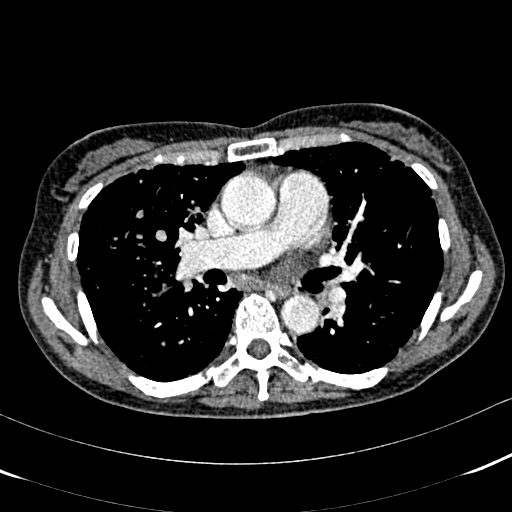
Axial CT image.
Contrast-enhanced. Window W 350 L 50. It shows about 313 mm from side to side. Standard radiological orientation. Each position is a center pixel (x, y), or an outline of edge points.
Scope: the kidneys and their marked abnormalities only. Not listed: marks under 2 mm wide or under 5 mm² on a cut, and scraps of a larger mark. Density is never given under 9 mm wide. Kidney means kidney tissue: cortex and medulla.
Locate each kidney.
No kidney is on this slice, which lies roughly 11 cm above the level of the kidneys.
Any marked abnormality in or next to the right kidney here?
No.
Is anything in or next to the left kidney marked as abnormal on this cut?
No.